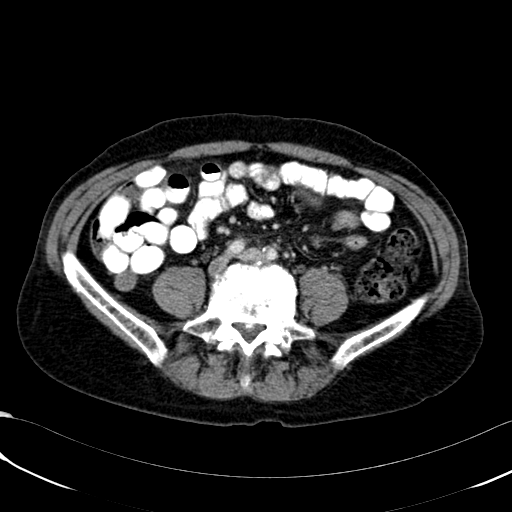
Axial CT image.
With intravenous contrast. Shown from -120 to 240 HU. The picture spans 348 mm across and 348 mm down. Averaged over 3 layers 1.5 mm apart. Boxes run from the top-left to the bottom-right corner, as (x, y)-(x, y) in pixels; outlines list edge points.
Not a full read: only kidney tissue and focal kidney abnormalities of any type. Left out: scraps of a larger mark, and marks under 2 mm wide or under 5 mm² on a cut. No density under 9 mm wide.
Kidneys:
The slice lies below the level of the kidneys, by less than 3 cm; no kidney tissue is cut.